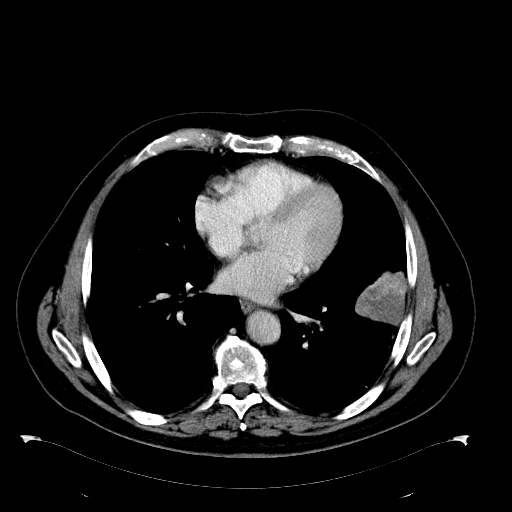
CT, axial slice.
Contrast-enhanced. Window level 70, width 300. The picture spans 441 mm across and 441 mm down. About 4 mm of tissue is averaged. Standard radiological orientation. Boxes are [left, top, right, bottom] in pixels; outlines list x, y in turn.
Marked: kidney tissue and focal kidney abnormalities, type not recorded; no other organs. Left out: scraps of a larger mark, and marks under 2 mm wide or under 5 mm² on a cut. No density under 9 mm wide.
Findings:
The slice lies above the level of the kidneys, by roughly 8 cm; no kidney tissue is cut.